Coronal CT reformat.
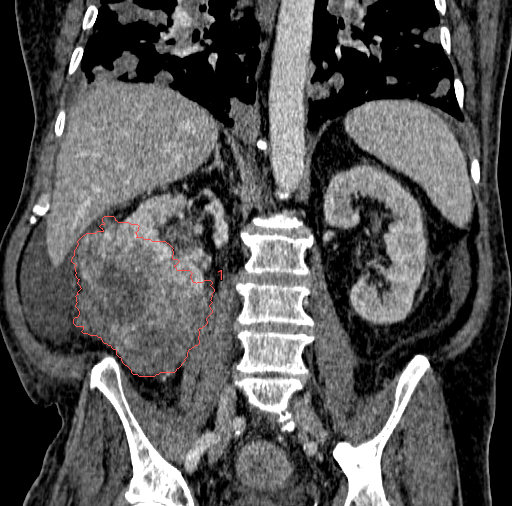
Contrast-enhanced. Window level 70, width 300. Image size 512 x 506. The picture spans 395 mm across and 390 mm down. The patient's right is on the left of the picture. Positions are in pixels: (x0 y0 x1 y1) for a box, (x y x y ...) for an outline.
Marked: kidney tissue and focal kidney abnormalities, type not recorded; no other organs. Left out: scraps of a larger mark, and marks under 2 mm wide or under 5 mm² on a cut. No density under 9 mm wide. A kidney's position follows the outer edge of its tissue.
Right kidney tissue: in two parts, outline (166 192 170 193 170 196 172 198 173 198 181 192 184 195 184 204 183 208 178 212 172 214 162 226 158 227 157 234 161 243 152 243 150 241 135 239 136 237 134 232 137 229 136 226 130 226 128 224 118 224 116 222 117 219 123 221 128 218 147 198 151 198 158 194 164 194) and outline (172 252 175 252 183 257 186 257 198 264 203 269 204 276 208 282 206 282 204 284 195 285 192 284 190 281 189 278 190 274 188 272 176 272 174 268 171 265 175 264 177 262 171 260). Left kidney tissue: (322 161 428 327).
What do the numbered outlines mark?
1. The right kidney has a lesion of 130 x 108 mm, mean about 50 HU, hypodense to the adjacent parenchyma (110 HU).
Marked but not outlined on the picture:
The right kidney has a lesion of 8 x 5 mm, at (169 190 180 199).